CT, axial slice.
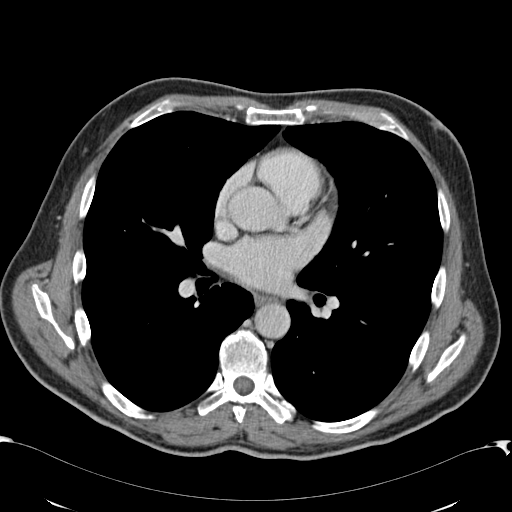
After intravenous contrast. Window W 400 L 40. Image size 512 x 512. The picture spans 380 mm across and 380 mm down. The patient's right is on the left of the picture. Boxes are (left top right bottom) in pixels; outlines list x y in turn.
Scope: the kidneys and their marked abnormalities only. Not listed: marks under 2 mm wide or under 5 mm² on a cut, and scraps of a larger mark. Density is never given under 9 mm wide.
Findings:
This slice is about 11 cm above the level of the kidneys and shows no kidney.